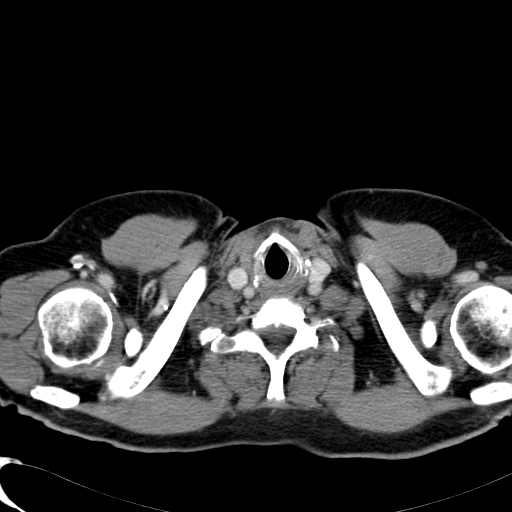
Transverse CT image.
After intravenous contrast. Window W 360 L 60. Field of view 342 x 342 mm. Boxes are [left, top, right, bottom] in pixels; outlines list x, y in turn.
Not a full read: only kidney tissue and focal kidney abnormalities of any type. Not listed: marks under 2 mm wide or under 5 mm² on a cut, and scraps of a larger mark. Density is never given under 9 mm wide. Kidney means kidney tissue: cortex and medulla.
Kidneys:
The slice lies above the level of the kidneys, by roughly 29 cm; no kidney tissue is cut.